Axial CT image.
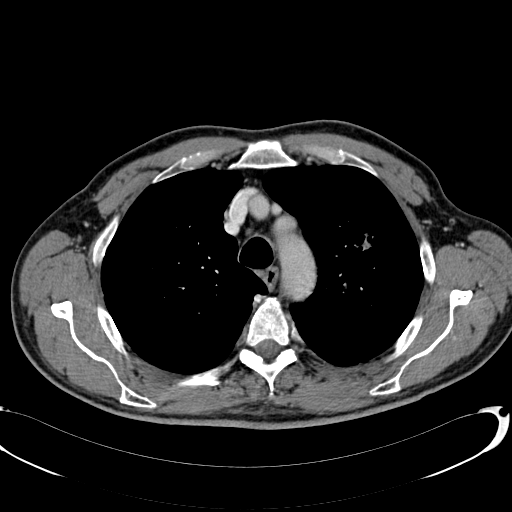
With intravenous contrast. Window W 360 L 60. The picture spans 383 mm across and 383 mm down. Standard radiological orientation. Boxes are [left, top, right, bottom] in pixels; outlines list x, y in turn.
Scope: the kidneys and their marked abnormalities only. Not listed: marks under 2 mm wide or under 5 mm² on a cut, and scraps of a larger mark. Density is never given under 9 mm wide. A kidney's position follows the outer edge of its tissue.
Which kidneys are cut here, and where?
No kidney is on this slice, which lies roughly 24 cm above the level of the kidneys.
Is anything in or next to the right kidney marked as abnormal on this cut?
No.
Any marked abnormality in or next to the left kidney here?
No.